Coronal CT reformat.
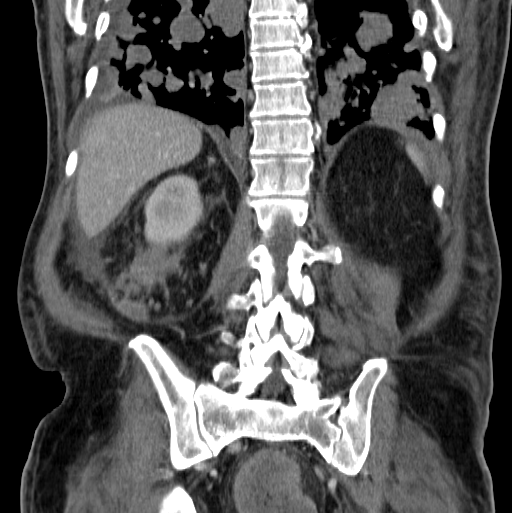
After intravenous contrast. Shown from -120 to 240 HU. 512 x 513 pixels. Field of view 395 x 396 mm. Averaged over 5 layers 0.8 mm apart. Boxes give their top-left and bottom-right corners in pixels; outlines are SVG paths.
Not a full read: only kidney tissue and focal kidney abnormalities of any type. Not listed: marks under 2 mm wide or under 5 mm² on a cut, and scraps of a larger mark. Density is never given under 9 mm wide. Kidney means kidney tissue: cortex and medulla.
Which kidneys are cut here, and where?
Right kidney tissue: in two parts, outline M136 294H140V297L137 301H122L119 303H111L110 300L118 295H135Z and outline M176 174L186 175L197 182L202 206L201 219L194 228L190 237L181 243H176L174 245V249L170 254H164L162 251H152L149 253L143 252L144 249H149L152 246L146 235L145 229V202L159 183L164 179Z. The left kidney is not seen on this cut.
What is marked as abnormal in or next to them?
- Lesion of the right kidney, 55 x 30 mm, outline M151 251H163L166 255H172L176 257L179 263V272L173 273L172 277L165 278L158 283H150L146 288L148 290H151L149 292L128 293L123 290H117L111 284L114 282H120L122 281L119 279L121 273H124L126 271V266L131 261L134 260L141 253H148Z; attenuation near 40 HU.
- The right kidney has a lesion of 34 x 16 mm, outline M120 301H140L146 305L151 306L159 305V308L158 309H152L150 311L151 318L143 323L134 319L127 318L120 314L118 312V309L114 306V304Z; mean about 40 HU.